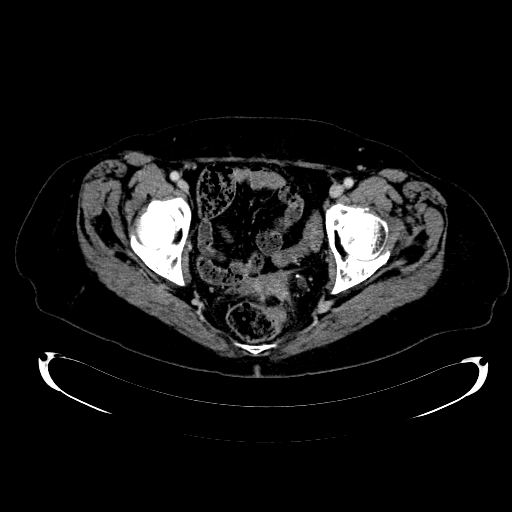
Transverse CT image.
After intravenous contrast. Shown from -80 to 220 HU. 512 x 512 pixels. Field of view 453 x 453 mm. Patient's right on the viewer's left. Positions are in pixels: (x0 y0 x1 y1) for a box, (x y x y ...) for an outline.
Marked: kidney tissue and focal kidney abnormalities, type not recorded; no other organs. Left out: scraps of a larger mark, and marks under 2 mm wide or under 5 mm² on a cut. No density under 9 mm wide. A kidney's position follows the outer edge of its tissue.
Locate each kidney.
This slice is roughly 14 cm below the level of the kidneys and shows no kidney.
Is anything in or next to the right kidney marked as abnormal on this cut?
No.
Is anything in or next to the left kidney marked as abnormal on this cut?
No.